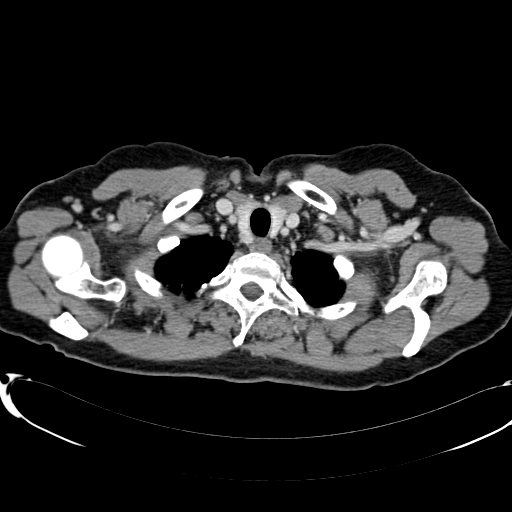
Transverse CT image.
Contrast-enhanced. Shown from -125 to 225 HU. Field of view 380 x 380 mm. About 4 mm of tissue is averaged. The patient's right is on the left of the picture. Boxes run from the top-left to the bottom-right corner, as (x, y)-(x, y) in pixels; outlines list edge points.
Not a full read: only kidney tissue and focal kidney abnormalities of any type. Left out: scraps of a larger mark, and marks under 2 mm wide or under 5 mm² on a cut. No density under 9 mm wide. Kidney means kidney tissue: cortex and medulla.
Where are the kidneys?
This slice is roughly 28 cm above the level of the kidneys and shows no kidney.
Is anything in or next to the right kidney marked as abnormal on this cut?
No.
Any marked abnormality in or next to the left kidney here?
No.